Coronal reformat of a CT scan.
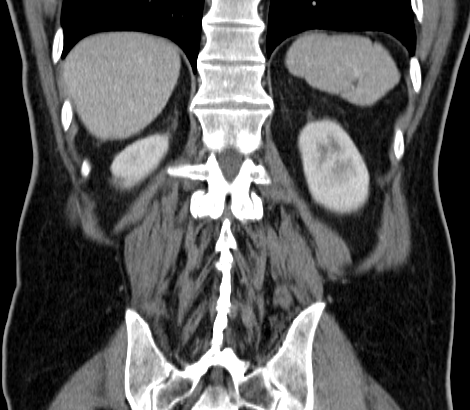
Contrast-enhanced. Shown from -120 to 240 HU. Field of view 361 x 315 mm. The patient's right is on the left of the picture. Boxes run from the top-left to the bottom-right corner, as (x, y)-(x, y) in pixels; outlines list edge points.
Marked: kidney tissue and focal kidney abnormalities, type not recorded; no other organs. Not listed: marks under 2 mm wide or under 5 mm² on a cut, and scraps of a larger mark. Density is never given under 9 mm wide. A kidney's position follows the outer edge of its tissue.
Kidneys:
Right kidney (109, 133)-(170, 186). Left kidney (297, 117)-(371, 215).
No focal abnormality is marked in either kidney on this image.